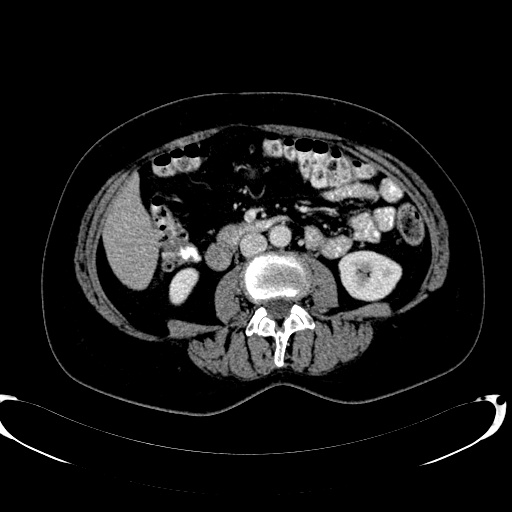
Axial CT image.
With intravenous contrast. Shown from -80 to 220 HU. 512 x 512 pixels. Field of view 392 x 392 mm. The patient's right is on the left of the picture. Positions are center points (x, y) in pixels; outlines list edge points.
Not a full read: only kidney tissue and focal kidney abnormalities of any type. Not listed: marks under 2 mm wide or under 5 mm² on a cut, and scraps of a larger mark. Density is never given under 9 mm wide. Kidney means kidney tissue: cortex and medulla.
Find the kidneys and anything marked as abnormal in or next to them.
Right kidney tissue: outline (188, 268) (193, 268) (199, 272) (199, 281) (197, 282) (196, 286) (193, 288) (192, 293) (189, 295) (188, 299) (183, 304) (174, 304) (171, 302) (170, 299) (171, 281) (174, 279) (176, 274) (181, 272) (182, 270), cut through its lower third. Left kidney tissue: outline (356, 251) (373, 251) (379, 253) (380, 255) (388, 257) (389, 259) (391, 259) (401, 266) (402, 274) (400, 281) (397, 283) (397, 285) (394, 287) (391, 293) (385, 298) (376, 300) (375, 302) (370, 302) (369, 300) (354, 298) (346, 290) (344, 284) (341, 281) (340, 269) (338, 268) (338, 264) (346, 255), at the level of its lower third.
No focal abnormality is marked in either kidney on this image.